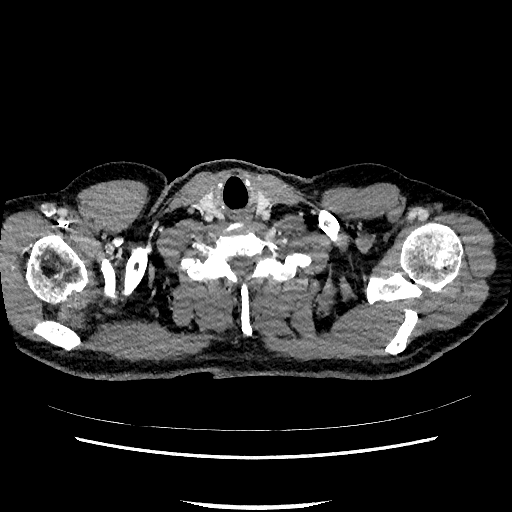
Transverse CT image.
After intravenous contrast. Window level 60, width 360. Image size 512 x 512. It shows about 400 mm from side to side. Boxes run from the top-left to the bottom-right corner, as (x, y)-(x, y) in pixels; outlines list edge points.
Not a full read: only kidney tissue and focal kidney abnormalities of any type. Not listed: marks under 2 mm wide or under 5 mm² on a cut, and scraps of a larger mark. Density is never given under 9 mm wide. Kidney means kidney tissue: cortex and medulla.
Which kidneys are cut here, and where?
This slice is about 28 cm above the level of the kidneys and shows no kidney.
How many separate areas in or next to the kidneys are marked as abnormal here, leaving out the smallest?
None.